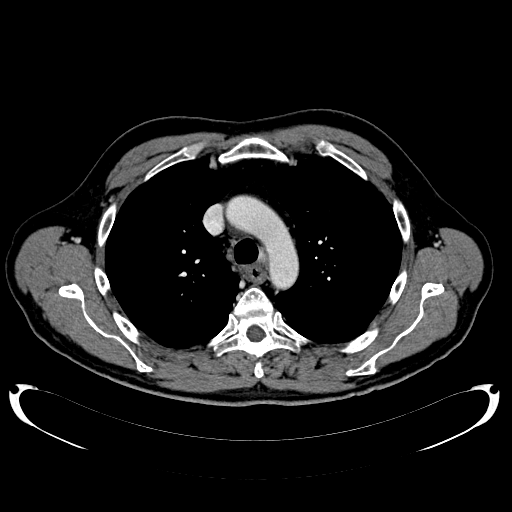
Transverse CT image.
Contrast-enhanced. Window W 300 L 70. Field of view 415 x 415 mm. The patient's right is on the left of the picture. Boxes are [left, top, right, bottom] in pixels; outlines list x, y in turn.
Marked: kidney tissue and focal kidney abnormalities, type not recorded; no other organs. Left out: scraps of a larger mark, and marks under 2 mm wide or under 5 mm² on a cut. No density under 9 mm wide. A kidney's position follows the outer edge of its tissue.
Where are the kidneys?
The slice lies above the level of the kidneys, by about 18 cm; no kidney tissue is cut.
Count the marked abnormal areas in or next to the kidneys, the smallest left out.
None.